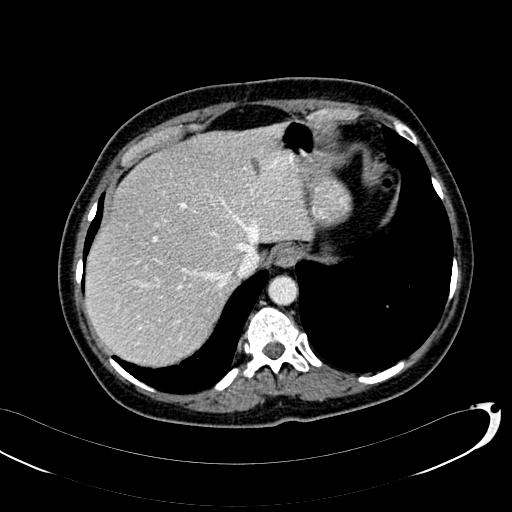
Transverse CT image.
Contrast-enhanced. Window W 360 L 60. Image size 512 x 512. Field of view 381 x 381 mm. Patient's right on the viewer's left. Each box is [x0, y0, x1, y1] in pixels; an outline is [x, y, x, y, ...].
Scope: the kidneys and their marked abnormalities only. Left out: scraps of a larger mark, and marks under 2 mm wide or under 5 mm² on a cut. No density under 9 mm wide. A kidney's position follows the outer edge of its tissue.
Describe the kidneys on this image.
No kidney is on this slice, which lies roughly 5 cm above the level of the kidneys.